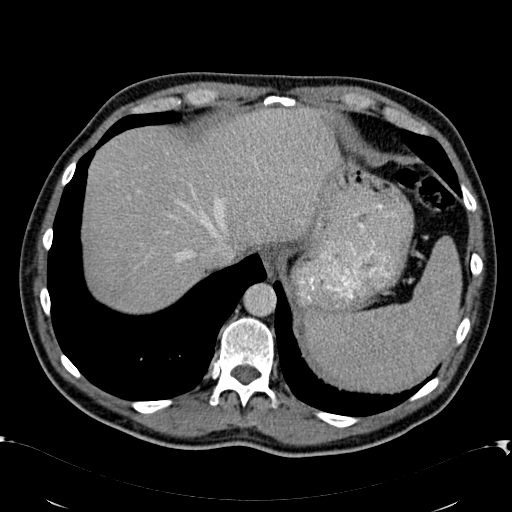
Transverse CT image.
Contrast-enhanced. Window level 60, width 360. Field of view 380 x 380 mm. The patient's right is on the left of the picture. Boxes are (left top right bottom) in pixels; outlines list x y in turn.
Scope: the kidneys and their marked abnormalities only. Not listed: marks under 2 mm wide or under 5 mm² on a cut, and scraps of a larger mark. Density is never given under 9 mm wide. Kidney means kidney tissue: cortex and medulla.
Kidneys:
No kidney is on this slice, which lies less than 3 cm above the level of the kidneys.